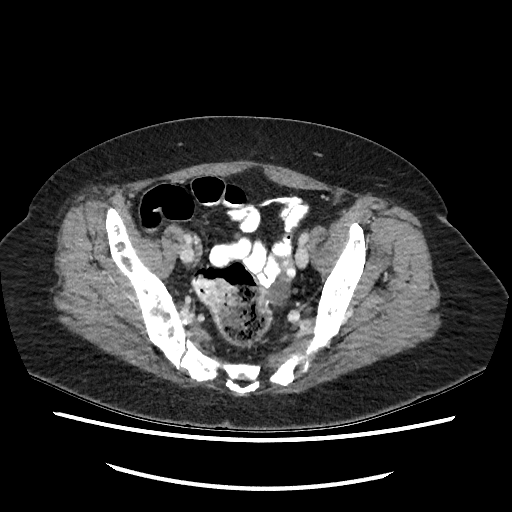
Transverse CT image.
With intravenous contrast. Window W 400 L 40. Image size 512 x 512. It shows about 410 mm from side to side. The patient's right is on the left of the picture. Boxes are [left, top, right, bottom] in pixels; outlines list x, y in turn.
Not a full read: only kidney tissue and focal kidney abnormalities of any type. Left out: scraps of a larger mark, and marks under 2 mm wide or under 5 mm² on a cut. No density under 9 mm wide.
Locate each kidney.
No kidney is on this slice, which lies roughly 7 cm below the level of the kidneys.
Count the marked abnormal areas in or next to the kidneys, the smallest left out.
None.